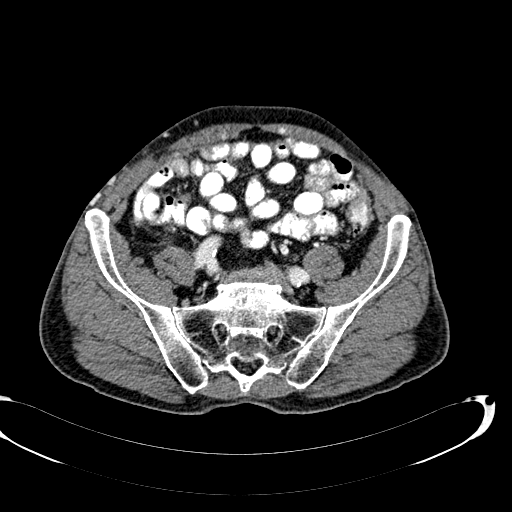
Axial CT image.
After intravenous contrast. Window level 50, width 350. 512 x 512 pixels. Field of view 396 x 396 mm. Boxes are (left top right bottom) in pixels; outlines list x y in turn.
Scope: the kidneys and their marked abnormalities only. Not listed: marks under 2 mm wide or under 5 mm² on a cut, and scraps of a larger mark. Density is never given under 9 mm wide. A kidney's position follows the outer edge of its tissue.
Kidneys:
No kidney is on this slice, which lies roughly 7 cm below the level of the kidney.